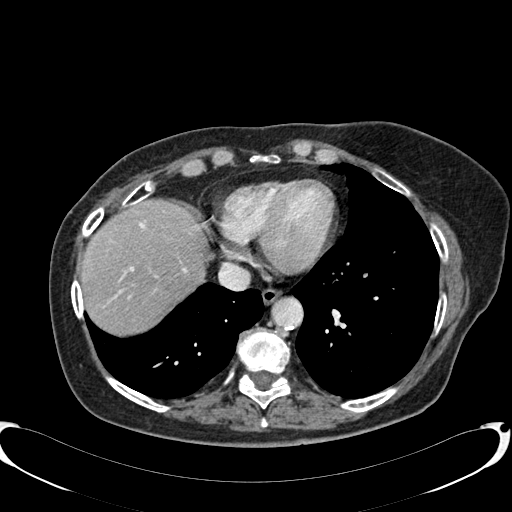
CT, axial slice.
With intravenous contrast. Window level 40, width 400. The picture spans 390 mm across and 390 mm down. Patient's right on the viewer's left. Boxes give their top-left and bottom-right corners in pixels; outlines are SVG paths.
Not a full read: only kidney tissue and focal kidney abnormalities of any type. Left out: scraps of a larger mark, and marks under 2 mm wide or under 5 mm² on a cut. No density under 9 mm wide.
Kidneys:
No kidney is on this slice, which lies about 8 cm above the level of the kidney.